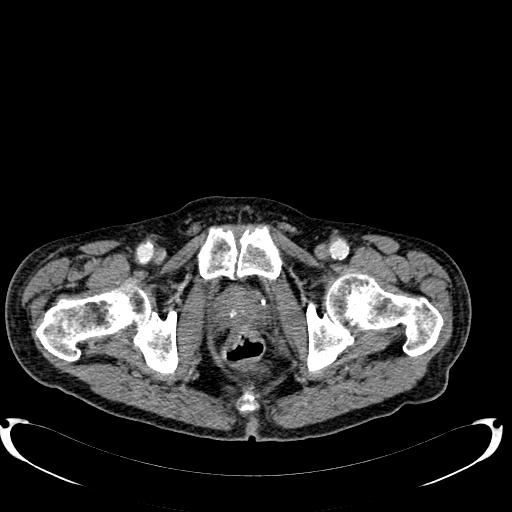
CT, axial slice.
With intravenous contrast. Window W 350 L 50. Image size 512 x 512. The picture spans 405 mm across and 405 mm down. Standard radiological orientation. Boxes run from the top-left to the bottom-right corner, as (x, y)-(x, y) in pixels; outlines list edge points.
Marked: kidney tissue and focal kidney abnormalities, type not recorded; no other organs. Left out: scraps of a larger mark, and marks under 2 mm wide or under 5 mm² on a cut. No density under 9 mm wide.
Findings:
This slice is about 17 cm below the level of the kidney and shows no kidney.